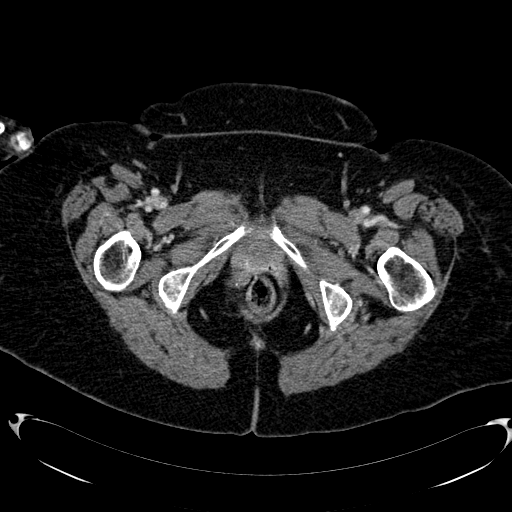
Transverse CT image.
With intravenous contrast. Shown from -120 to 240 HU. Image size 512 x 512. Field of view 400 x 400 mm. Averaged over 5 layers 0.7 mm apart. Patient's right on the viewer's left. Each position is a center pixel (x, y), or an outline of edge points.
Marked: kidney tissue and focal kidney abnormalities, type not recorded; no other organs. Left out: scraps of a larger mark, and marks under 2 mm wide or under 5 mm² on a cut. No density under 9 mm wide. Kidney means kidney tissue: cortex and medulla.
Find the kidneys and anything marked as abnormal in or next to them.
No kidney is on this slice, which lies roughly 17 cm below the level of the kidneys.